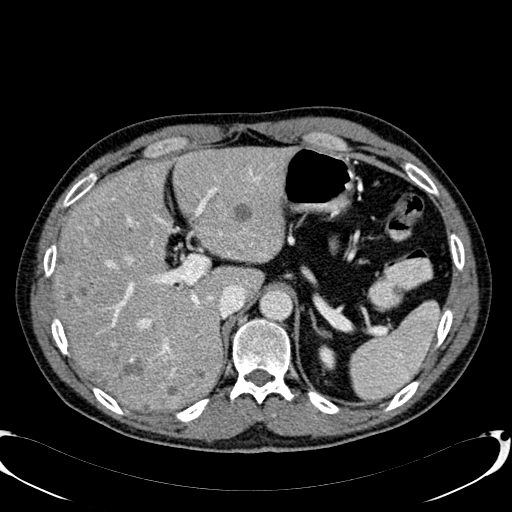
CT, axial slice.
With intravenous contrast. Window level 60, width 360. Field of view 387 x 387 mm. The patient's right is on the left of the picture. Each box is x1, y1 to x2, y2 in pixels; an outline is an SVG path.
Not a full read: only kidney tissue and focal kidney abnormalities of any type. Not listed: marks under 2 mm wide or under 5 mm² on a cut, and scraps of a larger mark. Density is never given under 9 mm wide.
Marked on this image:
The right kidney is not seen on this cut. The left renal parenchyma is at x1=317 y1=343 x2=338 y2=372, at the level of its upper third.
No focal abnormality is recorded in the left kidney on this cut.